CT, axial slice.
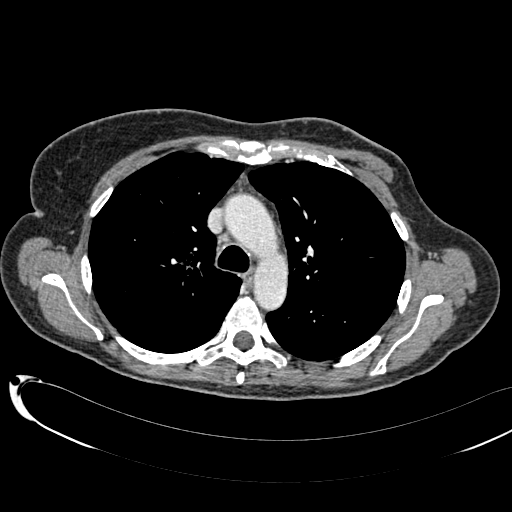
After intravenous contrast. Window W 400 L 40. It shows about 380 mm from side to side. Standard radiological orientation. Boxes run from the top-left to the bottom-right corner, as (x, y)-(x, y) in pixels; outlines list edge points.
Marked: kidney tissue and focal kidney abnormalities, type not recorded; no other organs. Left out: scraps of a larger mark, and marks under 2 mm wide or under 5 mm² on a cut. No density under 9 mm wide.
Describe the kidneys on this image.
No kidney is on this slice, which lies about 17 cm above the level of the kidneys.